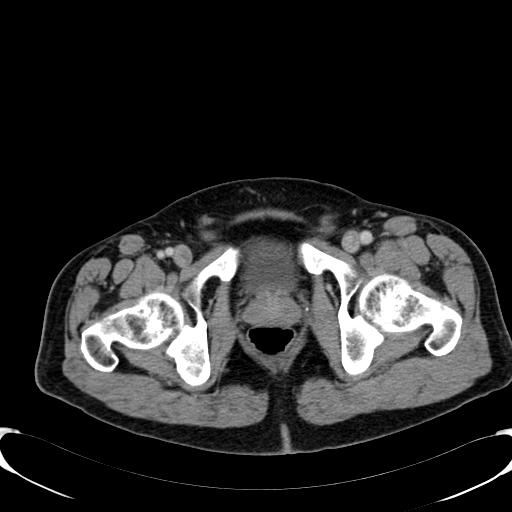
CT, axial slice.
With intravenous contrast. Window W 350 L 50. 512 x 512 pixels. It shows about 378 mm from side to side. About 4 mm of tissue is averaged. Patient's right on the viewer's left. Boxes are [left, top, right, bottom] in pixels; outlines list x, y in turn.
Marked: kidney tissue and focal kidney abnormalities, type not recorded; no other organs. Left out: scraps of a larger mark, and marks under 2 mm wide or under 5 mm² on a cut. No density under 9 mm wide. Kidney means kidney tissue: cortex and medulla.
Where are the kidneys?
No kidney is on this slice, which lies roughly 16 cm below the level of the kidney.
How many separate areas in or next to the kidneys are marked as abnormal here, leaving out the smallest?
None.